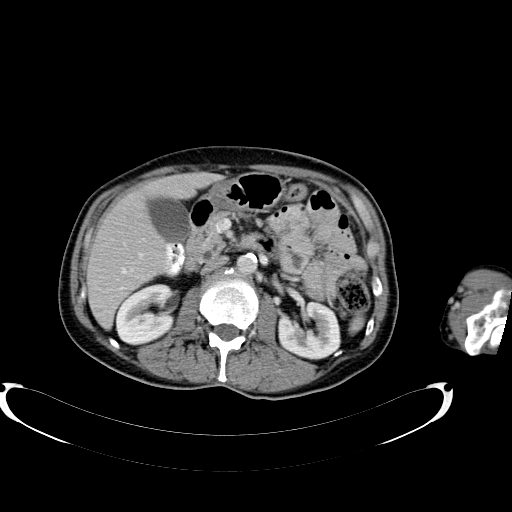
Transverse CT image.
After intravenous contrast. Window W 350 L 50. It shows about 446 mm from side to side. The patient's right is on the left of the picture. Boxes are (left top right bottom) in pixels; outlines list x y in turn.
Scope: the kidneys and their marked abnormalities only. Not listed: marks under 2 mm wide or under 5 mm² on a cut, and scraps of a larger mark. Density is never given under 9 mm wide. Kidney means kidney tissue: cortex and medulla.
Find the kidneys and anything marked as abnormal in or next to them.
Right kidney (114 283 176 346), cut through its middle third. Left kidney (276 300 342 361), at the level of its middle third.
No lesion is recorded in either kidney on this cut.